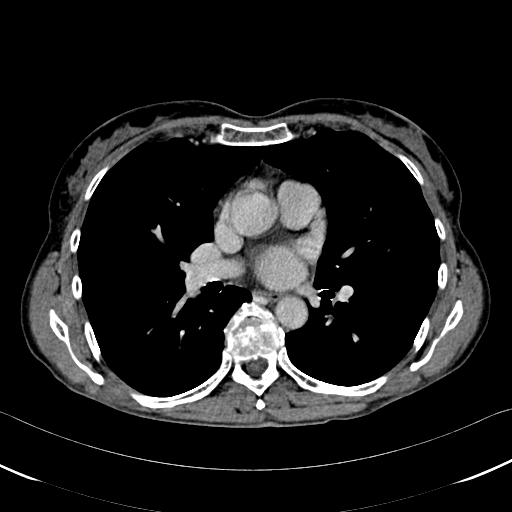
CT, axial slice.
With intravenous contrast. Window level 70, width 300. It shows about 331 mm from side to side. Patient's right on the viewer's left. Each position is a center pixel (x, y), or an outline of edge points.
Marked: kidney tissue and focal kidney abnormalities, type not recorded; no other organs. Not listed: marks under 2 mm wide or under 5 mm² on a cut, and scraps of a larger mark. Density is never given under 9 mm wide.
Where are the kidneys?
The slice lies above the level of the kidneys, by roughly 13 cm; no kidney tissue is cut.
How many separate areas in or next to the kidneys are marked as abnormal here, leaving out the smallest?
None.